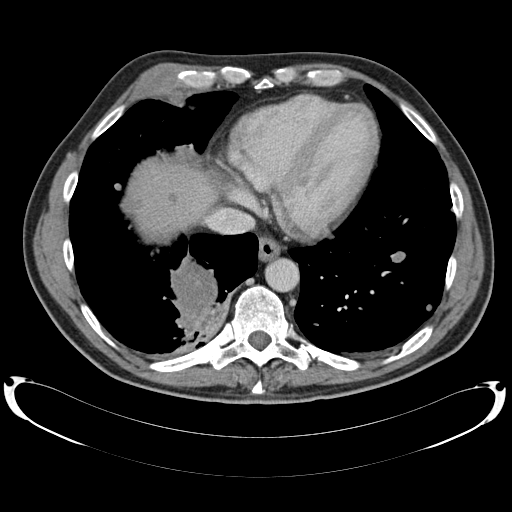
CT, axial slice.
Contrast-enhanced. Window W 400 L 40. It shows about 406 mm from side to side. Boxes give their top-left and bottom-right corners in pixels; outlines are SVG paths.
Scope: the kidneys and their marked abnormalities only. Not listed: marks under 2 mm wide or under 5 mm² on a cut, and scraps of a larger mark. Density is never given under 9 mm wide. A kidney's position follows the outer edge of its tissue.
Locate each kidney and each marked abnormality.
No kidney is on this slice, which lies roughly 7 cm above the level of the kidneys.